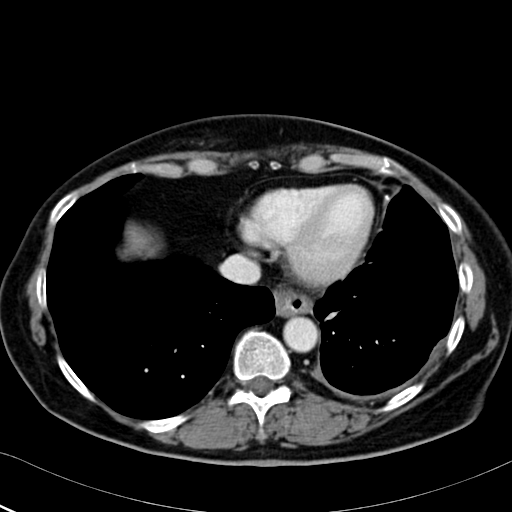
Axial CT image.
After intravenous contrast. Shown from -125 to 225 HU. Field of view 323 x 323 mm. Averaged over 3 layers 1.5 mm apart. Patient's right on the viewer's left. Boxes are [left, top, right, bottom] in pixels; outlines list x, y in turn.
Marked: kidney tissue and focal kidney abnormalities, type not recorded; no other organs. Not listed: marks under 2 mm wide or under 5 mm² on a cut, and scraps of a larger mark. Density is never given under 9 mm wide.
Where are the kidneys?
No kidney is on this slice, which lies roughly 6 cm above the level of the kidneys.
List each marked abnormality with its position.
None.